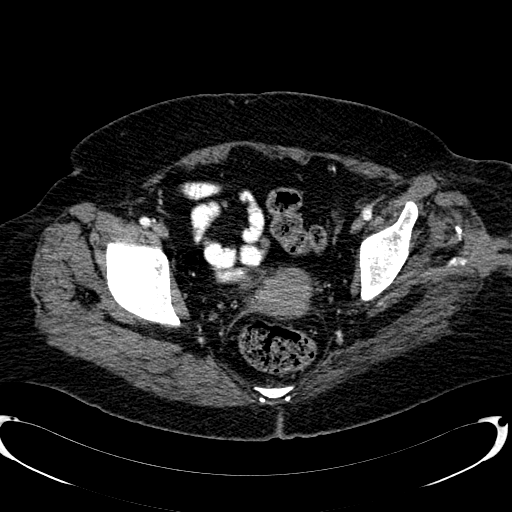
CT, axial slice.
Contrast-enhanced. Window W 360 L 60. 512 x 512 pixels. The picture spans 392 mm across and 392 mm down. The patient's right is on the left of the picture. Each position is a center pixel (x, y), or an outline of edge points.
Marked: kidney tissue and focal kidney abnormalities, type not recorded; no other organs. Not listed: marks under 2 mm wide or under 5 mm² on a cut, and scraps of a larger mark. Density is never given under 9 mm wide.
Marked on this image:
No kidney is on this slice, which lies roughly 16 cm below the level of the kidneys.